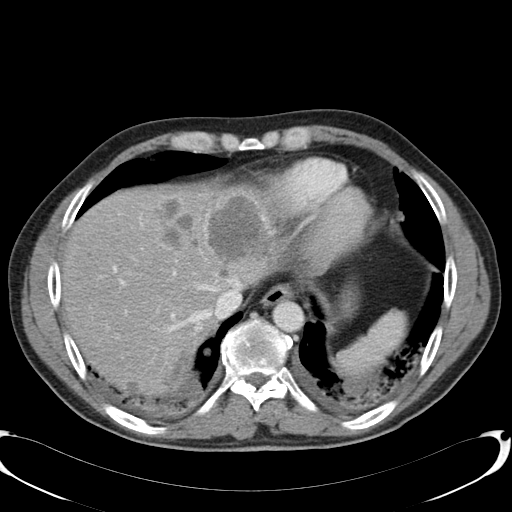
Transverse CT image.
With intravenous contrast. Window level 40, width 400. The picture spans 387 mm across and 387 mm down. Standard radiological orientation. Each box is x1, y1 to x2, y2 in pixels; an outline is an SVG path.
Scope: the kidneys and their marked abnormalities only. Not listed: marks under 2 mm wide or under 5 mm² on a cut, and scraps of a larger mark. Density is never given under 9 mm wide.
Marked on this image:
The slice lies above the level of the kidney, by about 5 cm; no kidney tissue is cut.